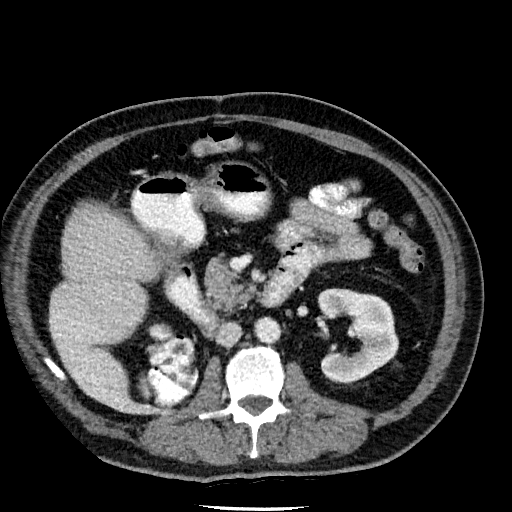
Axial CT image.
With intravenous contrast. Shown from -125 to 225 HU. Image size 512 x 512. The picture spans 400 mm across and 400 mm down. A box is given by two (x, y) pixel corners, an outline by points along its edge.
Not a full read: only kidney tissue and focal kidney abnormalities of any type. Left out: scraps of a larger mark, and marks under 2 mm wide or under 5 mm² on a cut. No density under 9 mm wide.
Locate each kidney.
The right kidney is absent. Left kidney (319, 287)-(399, 385); the slice crosses its mid portion.
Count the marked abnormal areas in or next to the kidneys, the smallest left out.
None.
No focal abnormality is marked in the left kidney on this image.